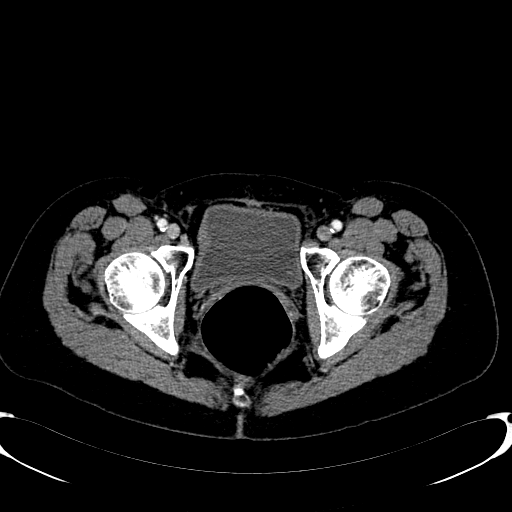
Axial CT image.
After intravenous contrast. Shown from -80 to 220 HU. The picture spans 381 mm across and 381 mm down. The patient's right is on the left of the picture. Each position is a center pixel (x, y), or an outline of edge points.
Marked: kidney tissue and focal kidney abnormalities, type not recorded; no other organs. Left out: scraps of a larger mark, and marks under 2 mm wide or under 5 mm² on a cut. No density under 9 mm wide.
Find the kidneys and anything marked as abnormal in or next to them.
No kidney is on this slice, which lies about 18 cm below the level of the kidneys.